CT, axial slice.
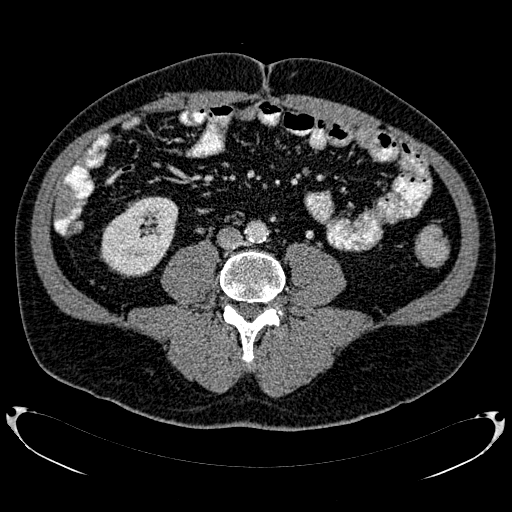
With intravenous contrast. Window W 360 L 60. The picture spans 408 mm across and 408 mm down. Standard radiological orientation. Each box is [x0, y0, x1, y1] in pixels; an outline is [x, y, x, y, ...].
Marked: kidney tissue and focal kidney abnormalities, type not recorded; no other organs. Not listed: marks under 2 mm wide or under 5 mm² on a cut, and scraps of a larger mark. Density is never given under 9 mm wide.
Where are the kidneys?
Right kidney tissue: outline [154, 197, 166, 198, 177, 207, 177, 225, 171, 245, 169, 246, 161, 261, 148, 274, 142, 276, 128, 276, 120, 274, 118, 271, 110, 267, 108, 263, 104, 260, 102, 255, 102, 243, 105, 228, 115, 218, 122, 215, 125, 211, 128, 210, 134, 203, 143, 200, 144, 198], at the level of its lower pole. The left kidney is not seen on this cut.
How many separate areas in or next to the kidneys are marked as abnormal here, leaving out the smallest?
None.
No focal lesion is recorded in the right kidney on this cut.